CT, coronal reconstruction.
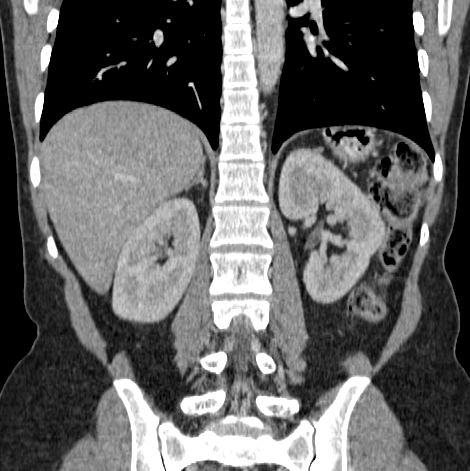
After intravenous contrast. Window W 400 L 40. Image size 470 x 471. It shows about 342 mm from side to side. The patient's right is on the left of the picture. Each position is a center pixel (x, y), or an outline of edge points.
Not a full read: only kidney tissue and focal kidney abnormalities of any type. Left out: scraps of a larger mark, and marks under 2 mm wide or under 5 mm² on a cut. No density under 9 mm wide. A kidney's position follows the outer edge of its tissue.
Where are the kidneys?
Right kidney tissue: outline (173, 198) (188, 198) (192, 200) (195, 204) (198, 218) (200, 221) (201, 242) (199, 248) (198, 262) (195, 266) (195, 273) (182, 299) (162, 322) (156, 322) (154, 324) (142, 324) (140, 322) (125, 322) (112, 309) (112, 295) (117, 261) (120, 258) (123, 251) (123, 246) (125, 242) (133, 232) (134, 228) (159, 204) (167, 202). Left kidney tissue: outline (294, 151) (317, 151) (323, 155) (330, 163) (338, 167) (341, 172) (353, 184) (364, 194) (372, 199) (371, 201) (378, 211) (378, 214) (381, 217) (381, 220) (384, 223) (389, 235) (386, 241) (379, 247) (375, 253) (368, 265) (368, 268) (354, 284) (353, 287) (342, 299) (338, 299) (334, 303) (320, 303) (310, 297) (307, 293) (304, 283) (305, 266) (312, 252) (325, 252) (326, 257) (329, 261) (334, 255) (338, 256) (340, 254) (343, 254) (346, 251) (346, 248) (350, 240) (350, 226) (347, 223) (340, 222) (335, 212) (336, 204) (328, 198) (321, 198) (316, 206) (318, 209) (315, 216) (309, 217) (307, 219) (291, 221) (280, 210) (278, 200) (278, 186) (285, 161) (288, 155).
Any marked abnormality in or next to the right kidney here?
No. The right kidney shows no marked focal lesion here.
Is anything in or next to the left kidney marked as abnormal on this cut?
No. No focal abnormality is marked in the left kidney on this image.